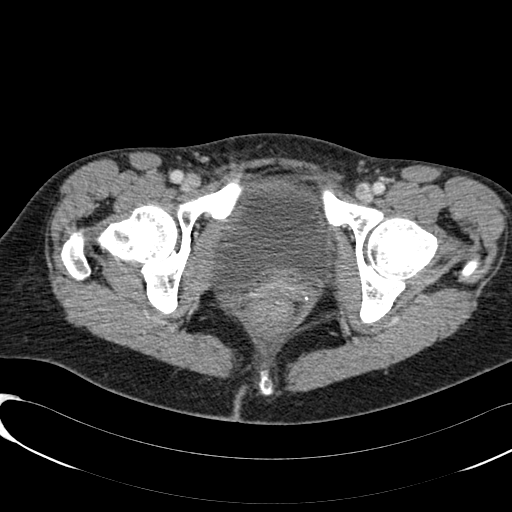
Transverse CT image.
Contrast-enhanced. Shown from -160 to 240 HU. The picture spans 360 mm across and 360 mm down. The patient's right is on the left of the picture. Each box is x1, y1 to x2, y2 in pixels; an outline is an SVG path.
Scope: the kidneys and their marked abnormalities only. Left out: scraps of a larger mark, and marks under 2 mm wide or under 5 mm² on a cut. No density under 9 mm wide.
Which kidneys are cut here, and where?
No kidney is on this slice, which lies about 17 cm below the level of the kidneys.
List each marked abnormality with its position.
None.